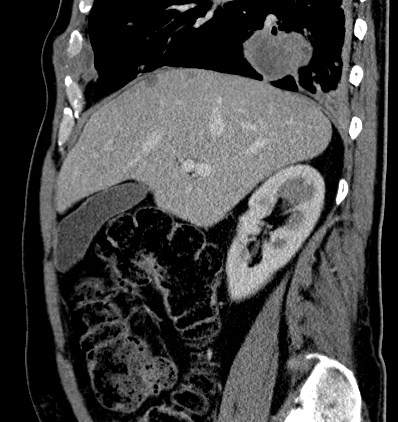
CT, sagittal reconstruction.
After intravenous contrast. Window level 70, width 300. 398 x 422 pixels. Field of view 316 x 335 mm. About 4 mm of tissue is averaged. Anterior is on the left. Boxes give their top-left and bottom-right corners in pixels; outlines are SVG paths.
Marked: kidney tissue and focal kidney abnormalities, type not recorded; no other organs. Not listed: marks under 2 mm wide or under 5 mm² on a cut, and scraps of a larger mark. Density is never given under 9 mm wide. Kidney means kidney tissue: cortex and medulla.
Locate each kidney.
Right kidney tissue: x1=224 y1=162 x2=327 y2=301.
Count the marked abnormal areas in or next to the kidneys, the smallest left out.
None.
No abnormality is recorded in the right kidney on this cut.